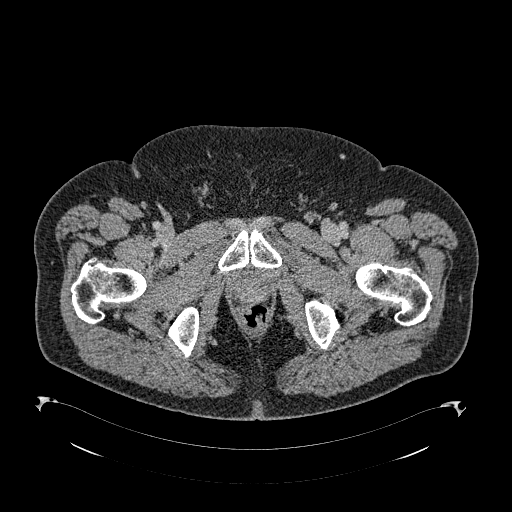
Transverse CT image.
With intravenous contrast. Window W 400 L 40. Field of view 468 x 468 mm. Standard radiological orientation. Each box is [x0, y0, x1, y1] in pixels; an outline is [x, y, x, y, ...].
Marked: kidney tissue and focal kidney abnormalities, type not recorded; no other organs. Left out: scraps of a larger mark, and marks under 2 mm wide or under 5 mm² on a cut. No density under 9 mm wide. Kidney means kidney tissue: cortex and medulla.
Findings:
No kidney is on this slice, which lies roughly 24 cm below the level of the kidneys.